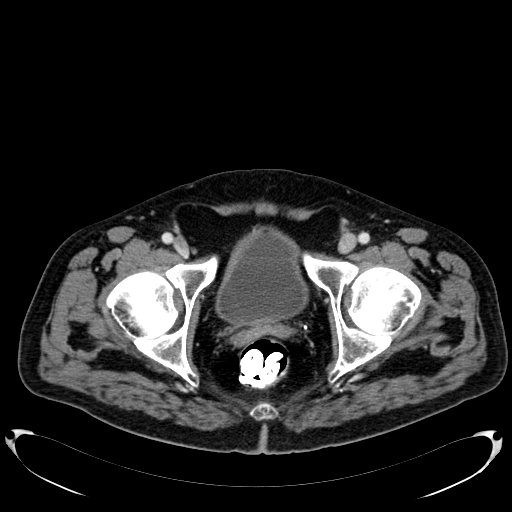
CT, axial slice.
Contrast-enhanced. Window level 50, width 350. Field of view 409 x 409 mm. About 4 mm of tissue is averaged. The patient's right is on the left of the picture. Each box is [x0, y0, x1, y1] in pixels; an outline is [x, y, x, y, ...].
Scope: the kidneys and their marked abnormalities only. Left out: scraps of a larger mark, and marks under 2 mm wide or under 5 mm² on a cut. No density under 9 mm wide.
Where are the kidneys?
No kidney is on this slice, which lies about 18 cm below the level of the kidneys.
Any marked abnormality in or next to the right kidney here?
No.
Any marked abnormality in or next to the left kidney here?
No.